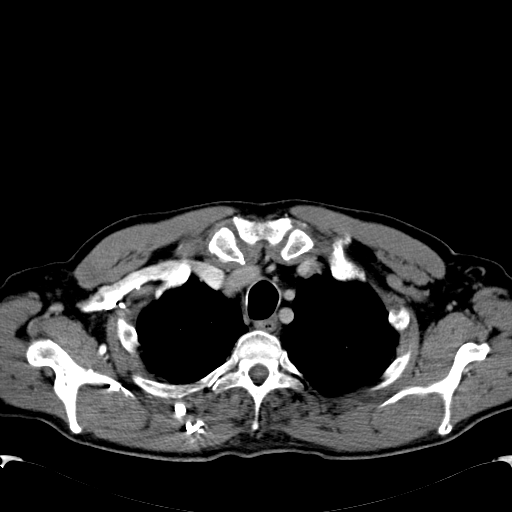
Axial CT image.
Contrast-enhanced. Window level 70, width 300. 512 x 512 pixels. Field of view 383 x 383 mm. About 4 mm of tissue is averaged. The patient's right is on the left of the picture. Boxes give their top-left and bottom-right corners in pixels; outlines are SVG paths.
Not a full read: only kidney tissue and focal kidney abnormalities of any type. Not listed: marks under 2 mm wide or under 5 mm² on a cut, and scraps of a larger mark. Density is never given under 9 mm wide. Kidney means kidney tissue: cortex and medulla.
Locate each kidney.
No kidney is on this slice, which lies roughly 23 cm above the level of the kidneys.
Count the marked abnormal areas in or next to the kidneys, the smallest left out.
None.